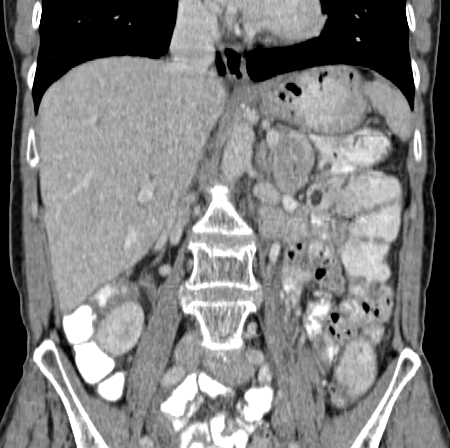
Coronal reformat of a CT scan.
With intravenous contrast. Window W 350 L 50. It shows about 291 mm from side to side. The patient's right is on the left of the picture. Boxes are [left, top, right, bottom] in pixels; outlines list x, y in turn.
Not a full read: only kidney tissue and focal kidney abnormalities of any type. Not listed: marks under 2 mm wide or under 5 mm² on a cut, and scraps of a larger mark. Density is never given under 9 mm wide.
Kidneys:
Right kidney [98, 300, 145, 357]. No left kidney on this image.
No focal abnormality is marked in the right kidney on this image.